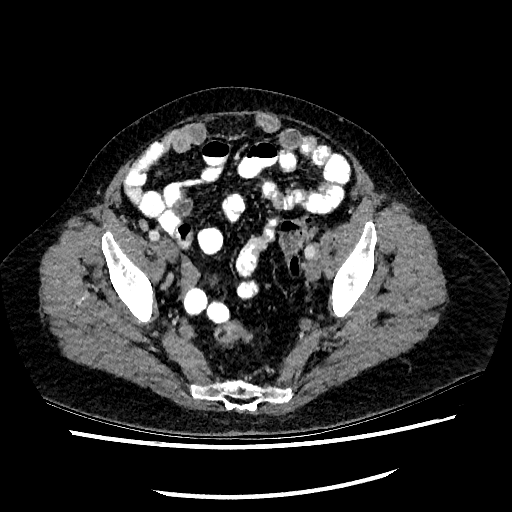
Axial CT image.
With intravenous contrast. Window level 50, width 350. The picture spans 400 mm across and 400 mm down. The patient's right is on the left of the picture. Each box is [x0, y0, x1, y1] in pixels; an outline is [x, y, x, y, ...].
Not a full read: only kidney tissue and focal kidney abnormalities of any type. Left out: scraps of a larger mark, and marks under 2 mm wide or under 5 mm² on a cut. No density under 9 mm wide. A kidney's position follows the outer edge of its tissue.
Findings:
This slice is about 9 cm below the level of the kidneys and shows no kidney.